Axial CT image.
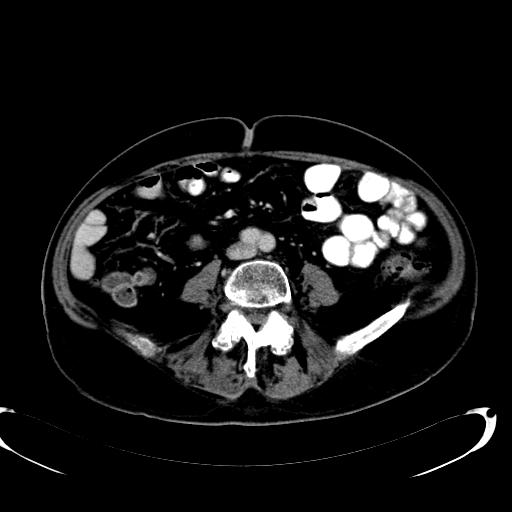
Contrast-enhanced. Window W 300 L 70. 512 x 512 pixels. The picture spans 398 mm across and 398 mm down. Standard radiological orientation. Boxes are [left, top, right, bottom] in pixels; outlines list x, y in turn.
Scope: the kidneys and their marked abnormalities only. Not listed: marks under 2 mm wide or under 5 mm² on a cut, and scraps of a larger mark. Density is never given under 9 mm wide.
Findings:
No kidney is on this slice, which lies roughly 4 cm below the level of the kidneys.